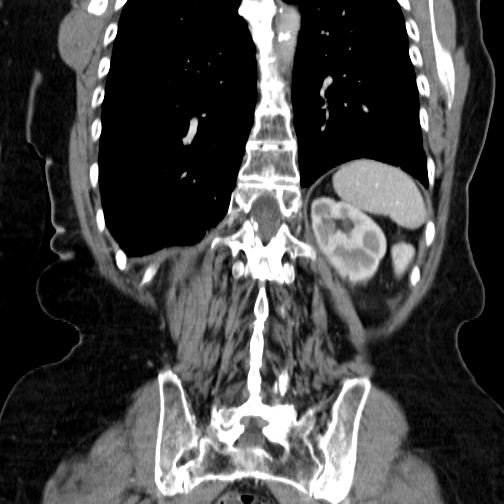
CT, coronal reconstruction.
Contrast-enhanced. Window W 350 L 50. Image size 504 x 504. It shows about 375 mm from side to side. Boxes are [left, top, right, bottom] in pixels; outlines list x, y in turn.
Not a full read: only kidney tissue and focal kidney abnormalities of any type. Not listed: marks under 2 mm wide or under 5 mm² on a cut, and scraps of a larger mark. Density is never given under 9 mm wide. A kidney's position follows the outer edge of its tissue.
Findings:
No right kidney on this image. Left kidney [310, 195, 389, 283].
[{"finding": "abnormality", "kidney": "left", "notes": "seen only at its margin on this cut", "location": "[341, 209, 348, 214]"},
{"finding": "abnormality", "kidney": "left", "notes": "under 5 mm on this cut", "location": "[344, 274, 350, 281]"}]